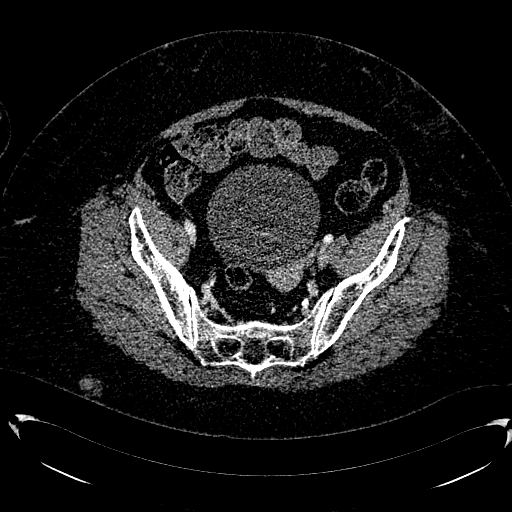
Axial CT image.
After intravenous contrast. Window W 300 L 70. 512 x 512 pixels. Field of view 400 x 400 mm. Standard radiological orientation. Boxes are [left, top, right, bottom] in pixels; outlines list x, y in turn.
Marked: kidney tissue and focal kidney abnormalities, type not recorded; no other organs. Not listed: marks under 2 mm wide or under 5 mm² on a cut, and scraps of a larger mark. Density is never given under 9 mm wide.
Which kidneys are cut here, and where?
The slice lies below the level of the kidneys, by roughly 8 cm; no kidney tissue is cut.
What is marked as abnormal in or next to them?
None.